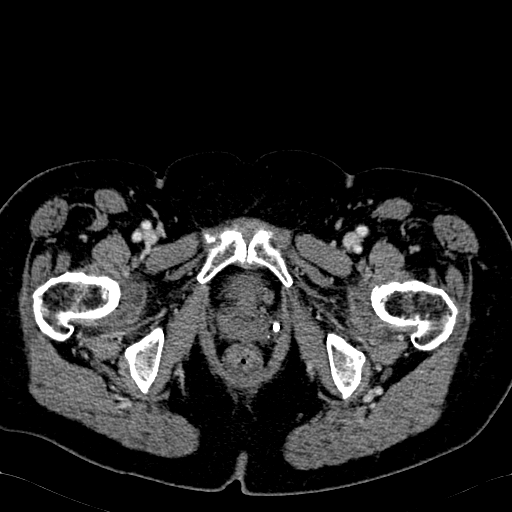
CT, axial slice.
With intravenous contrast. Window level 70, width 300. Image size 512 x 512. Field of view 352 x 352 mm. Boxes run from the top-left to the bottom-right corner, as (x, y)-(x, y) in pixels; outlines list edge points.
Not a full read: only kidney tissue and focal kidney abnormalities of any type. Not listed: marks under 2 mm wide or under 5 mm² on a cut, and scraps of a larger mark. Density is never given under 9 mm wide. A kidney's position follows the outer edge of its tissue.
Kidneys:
This slice is roughly 19 cm below the level of the kidney and shows no kidney.